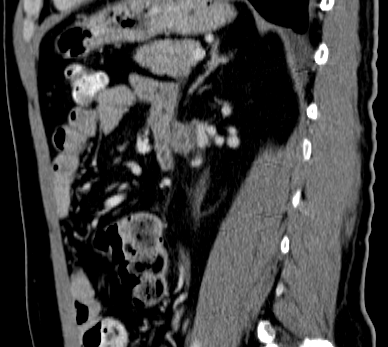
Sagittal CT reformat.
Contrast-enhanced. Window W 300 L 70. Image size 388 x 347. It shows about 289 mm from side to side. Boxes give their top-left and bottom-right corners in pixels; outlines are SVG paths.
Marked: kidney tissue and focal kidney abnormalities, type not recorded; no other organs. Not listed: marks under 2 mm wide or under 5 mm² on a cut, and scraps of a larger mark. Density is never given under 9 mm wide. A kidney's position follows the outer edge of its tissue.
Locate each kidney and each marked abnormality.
On the left, this cut meets only the focal lesion; it joins the kidney tissue on other slices.
27 by 24 mm focal lesion of the left kidney, at x1=168 y1=122 x2=204 y2=156; about 55 HU inside.